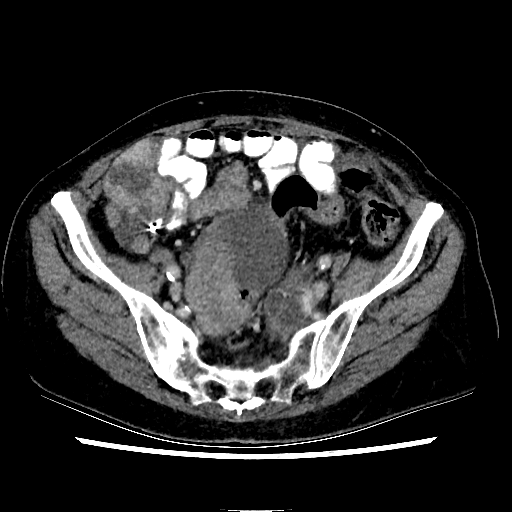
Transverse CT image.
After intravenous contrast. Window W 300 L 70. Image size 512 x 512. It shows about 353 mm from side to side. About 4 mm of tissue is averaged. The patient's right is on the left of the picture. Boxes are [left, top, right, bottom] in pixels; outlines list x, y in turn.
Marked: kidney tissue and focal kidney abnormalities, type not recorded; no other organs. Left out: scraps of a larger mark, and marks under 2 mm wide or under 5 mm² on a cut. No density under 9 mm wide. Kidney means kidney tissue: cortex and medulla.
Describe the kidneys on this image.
This slice is about 8 cm below the level of the kidneys and shows no kidney.